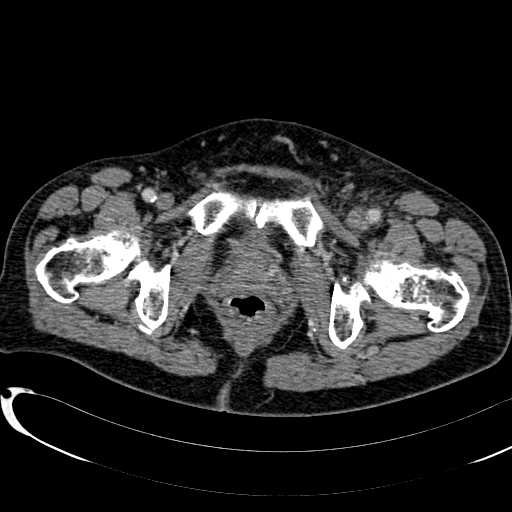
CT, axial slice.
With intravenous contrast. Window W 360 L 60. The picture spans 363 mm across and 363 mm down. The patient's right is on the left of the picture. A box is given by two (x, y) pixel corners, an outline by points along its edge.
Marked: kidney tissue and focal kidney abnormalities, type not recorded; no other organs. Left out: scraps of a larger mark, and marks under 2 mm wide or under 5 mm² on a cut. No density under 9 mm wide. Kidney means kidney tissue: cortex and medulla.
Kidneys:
No kidney is on this slice, which lies about 14 cm below the level of the kidneys.